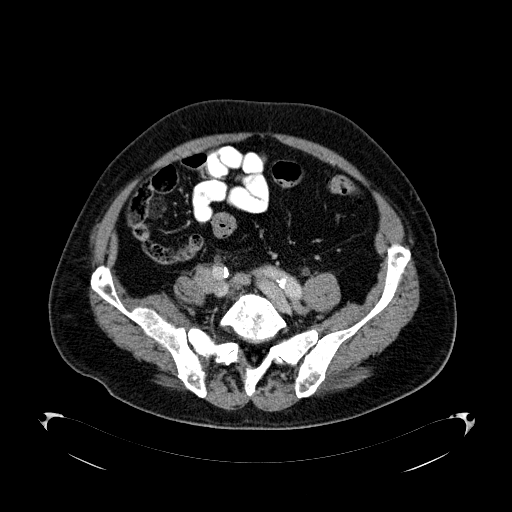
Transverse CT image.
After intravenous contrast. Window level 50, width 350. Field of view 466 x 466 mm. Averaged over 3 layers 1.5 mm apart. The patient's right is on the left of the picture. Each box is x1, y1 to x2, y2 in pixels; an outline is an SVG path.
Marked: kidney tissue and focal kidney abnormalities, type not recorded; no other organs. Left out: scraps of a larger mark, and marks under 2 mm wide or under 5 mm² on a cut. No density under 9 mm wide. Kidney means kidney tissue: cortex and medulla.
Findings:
No kidney is on this slice, which lies roughly 9 cm below the level of the kidneys.